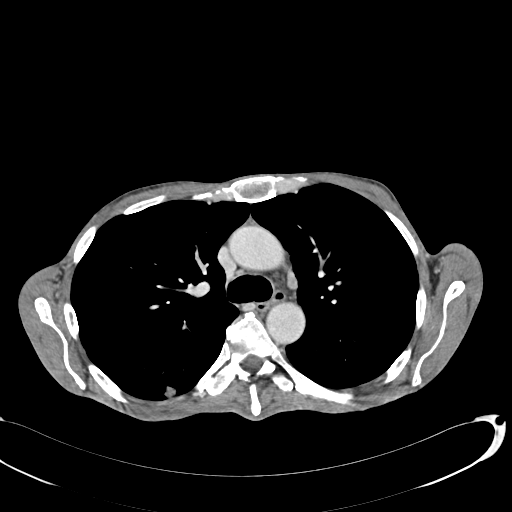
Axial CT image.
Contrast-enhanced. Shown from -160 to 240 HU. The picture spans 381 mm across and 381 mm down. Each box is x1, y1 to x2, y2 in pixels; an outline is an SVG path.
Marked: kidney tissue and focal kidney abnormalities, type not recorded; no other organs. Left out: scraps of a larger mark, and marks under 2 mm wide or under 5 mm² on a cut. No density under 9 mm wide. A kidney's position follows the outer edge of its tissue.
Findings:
This slice is about 23 cm above the level of the kidney and shows no kidney.